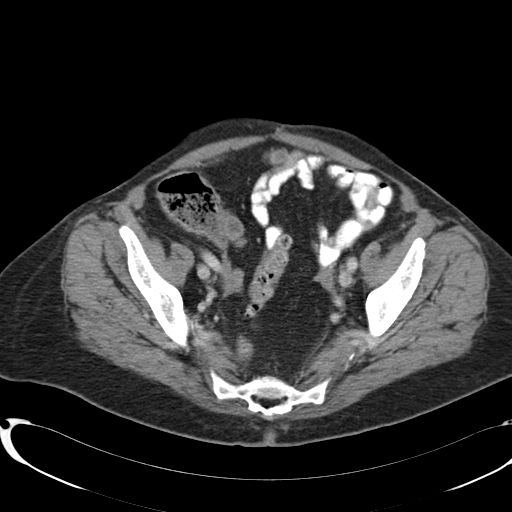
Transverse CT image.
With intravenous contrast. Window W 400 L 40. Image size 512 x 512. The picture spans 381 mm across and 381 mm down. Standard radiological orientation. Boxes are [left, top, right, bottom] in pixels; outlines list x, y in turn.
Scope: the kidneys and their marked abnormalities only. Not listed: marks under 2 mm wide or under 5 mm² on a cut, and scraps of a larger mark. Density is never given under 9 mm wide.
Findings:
No kidney is on this slice, which lies roughly 9 cm below the level of the kidneys.